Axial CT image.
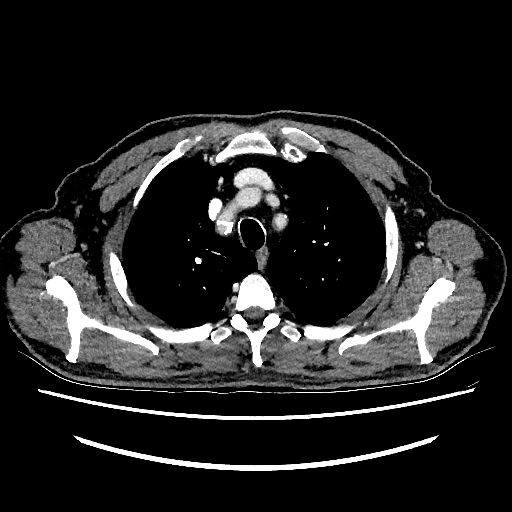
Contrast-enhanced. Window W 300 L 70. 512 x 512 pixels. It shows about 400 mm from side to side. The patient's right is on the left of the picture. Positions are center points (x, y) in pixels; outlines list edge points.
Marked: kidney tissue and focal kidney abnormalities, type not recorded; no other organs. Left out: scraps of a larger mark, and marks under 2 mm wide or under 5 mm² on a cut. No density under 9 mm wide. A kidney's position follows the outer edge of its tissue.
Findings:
The slice lies above the level of the kidneys, by roughly 19 cm; no kidney tissue is cut.